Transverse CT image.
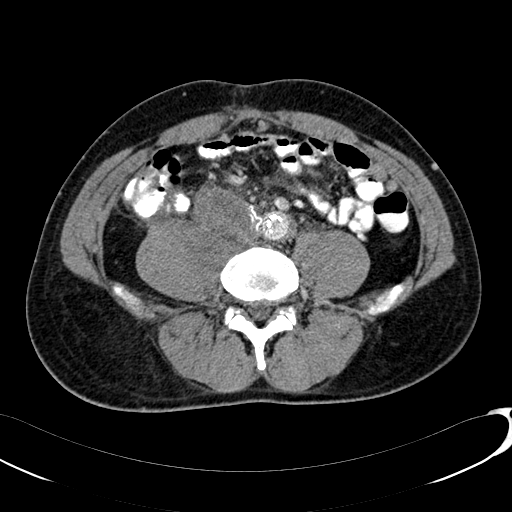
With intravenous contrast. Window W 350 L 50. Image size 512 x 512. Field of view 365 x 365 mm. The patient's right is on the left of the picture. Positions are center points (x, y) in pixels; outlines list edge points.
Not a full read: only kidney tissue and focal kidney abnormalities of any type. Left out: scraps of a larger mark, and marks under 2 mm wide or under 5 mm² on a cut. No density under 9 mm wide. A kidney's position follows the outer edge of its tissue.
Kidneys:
The slice lies below the level of the kidneys, by roughly 4 cm; no kidney tissue is cut.